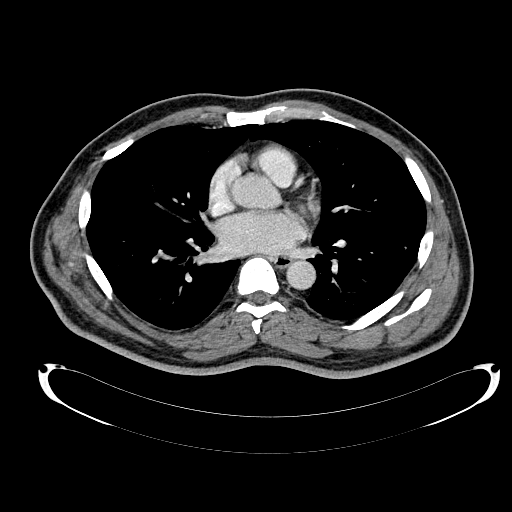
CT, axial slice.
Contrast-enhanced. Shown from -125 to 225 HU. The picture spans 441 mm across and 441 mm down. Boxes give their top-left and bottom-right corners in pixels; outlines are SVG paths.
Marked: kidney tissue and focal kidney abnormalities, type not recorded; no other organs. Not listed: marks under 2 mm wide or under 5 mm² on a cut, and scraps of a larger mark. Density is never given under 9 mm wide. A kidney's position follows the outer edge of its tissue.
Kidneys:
The slice lies above the level of the kidneys, by roughly 11 cm; no kidney tissue is cut.